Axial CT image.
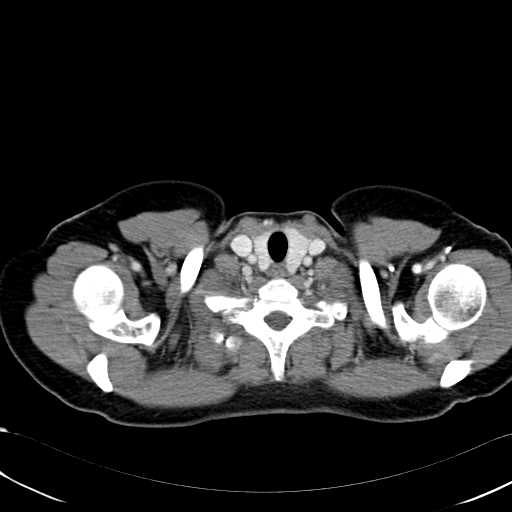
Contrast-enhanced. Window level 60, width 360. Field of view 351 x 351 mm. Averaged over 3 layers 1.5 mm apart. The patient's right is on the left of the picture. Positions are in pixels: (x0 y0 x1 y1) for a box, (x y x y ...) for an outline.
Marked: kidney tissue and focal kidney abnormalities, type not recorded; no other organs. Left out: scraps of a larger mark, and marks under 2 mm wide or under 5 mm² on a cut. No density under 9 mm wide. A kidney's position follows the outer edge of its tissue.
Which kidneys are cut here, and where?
The slice lies above the level of the kidneys, by about 23 cm; no kidney tissue is cut.
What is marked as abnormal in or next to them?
None.